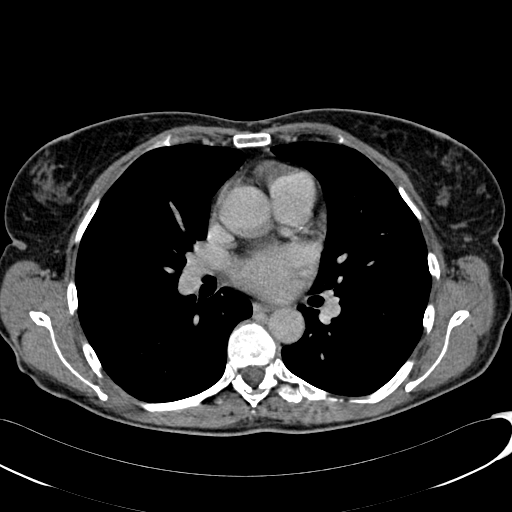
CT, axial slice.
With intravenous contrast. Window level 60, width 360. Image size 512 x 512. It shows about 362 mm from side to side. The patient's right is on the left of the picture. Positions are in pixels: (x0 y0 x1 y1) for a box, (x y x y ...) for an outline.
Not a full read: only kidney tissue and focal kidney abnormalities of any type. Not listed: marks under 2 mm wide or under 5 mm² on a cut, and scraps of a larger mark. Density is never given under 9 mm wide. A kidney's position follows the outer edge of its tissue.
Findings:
The slice lies above the level of the kidneys, by about 10 cm; no kidney tissue is cut.